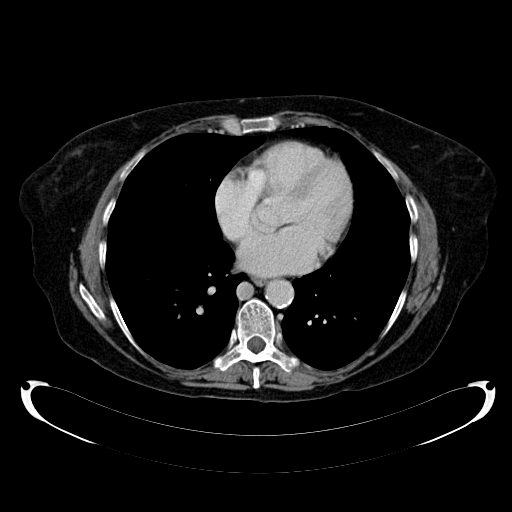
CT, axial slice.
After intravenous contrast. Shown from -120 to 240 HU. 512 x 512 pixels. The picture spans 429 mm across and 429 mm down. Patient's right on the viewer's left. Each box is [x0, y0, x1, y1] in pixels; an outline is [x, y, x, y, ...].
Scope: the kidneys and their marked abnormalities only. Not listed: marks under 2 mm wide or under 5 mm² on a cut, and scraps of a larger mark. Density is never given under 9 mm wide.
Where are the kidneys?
This slice is about 9 cm above the level of the kidney and shows no kidney.
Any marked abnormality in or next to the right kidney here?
No.
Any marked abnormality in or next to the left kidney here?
No.